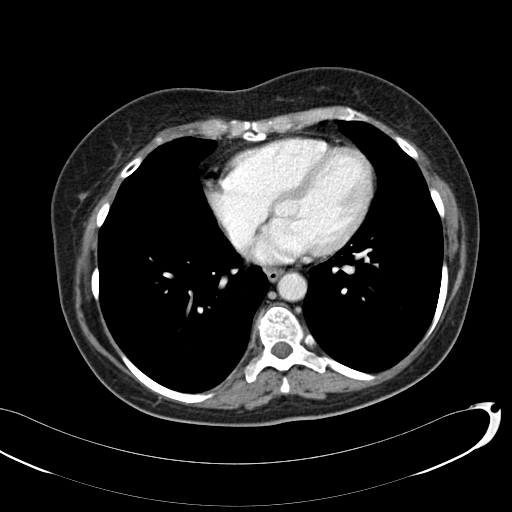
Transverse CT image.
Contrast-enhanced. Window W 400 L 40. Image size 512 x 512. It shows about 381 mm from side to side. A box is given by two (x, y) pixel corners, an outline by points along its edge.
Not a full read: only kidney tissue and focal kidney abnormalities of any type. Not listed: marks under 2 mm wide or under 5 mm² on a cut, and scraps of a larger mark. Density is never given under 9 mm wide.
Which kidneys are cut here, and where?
This slice is about 10 cm above the level of the kidneys and shows no kidney.
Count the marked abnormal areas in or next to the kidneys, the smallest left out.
None.